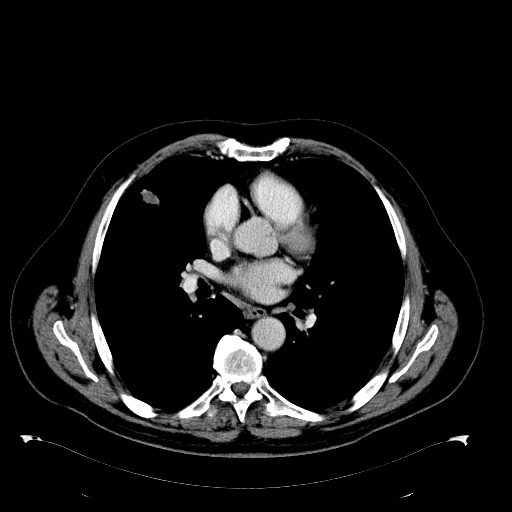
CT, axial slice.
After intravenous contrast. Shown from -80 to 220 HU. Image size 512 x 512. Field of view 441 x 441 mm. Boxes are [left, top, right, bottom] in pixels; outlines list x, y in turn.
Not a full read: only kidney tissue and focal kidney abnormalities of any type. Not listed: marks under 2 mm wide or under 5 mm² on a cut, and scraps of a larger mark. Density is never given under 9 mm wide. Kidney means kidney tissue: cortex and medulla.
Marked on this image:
The slice lies above the level of the kidneys, by roughly 10 cm; no kidney tissue is cut.